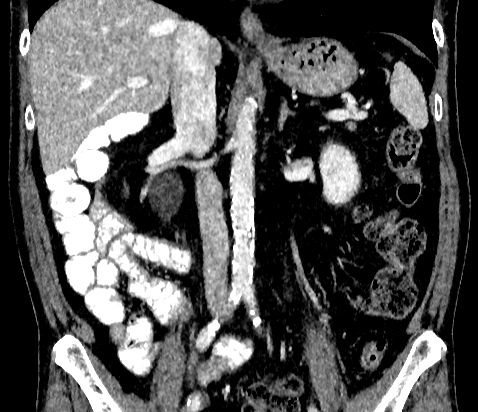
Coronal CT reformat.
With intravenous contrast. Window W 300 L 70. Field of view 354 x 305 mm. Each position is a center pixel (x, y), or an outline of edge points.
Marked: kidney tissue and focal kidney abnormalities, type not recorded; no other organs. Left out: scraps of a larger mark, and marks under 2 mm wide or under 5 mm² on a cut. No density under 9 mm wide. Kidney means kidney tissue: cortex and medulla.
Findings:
The right kidney is not seen on this cut. Left kidney tissue: outline (329, 143) (337, 143) (345, 147) (353, 154) (356, 158) (358, 171) (360, 174) (360, 184) (358, 186) (356, 193) (349, 201) (342, 205) (329, 204) (323, 197) (323, 180) (320, 172) (319, 161) (323, 148).
No lesion is recorded in the left kidney on this cut.